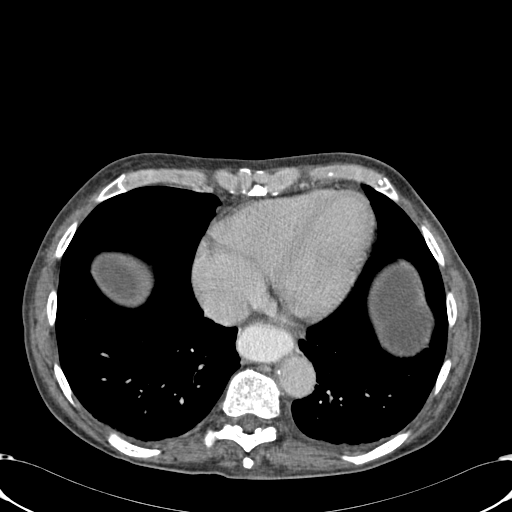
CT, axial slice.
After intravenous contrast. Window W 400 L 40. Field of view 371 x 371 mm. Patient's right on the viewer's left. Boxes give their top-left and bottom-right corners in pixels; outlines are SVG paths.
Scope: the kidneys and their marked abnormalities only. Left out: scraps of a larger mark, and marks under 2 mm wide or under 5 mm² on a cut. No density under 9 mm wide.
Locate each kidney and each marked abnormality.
No kidney is on this slice, which lies roughly 11 cm above the level of the kidneys.